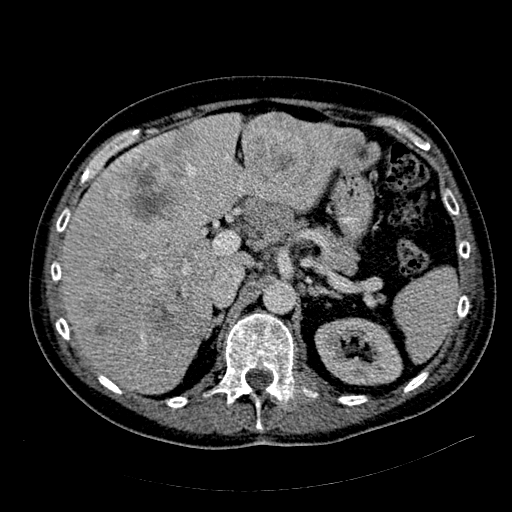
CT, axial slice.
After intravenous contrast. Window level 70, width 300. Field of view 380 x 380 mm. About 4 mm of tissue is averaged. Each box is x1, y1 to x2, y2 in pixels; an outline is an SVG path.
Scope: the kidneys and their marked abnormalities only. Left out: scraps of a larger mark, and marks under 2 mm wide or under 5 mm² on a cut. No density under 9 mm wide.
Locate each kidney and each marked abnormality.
The right kidney is not seen on this cut. Left kidney tissue: x1=313 y1=317 x2=402 y2=387.
No focal abnormality is marked in the left kidney on this image.